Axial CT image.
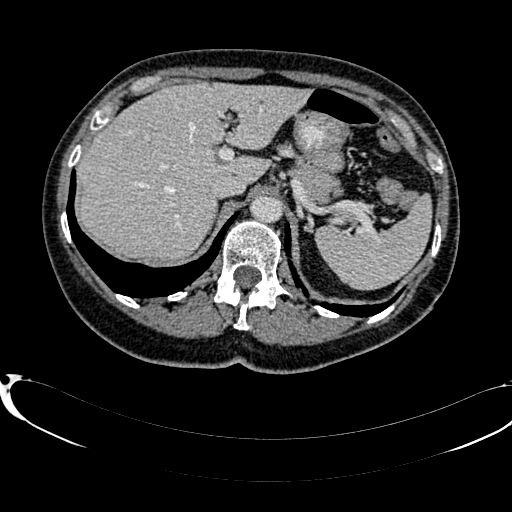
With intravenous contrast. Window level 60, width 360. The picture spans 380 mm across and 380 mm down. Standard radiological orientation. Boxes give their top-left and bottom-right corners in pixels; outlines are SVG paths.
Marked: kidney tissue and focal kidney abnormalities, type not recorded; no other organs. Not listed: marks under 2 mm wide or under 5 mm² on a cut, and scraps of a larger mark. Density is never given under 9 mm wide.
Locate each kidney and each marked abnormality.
No kidney is on this slice, which lies less than 3 cm above the level of the kidneys.